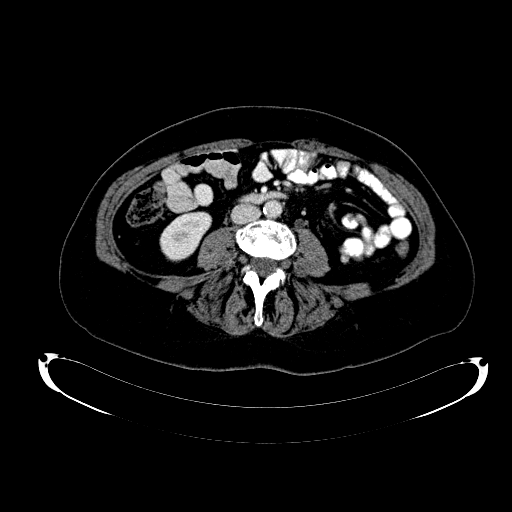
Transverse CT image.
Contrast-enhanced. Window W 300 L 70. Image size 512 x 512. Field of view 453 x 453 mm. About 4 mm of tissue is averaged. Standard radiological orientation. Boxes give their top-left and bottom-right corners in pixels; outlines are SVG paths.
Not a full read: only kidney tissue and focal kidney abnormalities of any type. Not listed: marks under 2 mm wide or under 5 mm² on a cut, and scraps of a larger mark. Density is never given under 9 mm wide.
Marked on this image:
Right kidney tissue: outline M198 211L207 212L211 217V225L208 231L201 238L197 249L189 258L184 260L172 261L167 259L163 253L162 247L160 246V236L162 235L164 229L177 217Z, cut through its lower third. No left kidney on this image.
No focal abnormality is marked in the right kidney on this image.